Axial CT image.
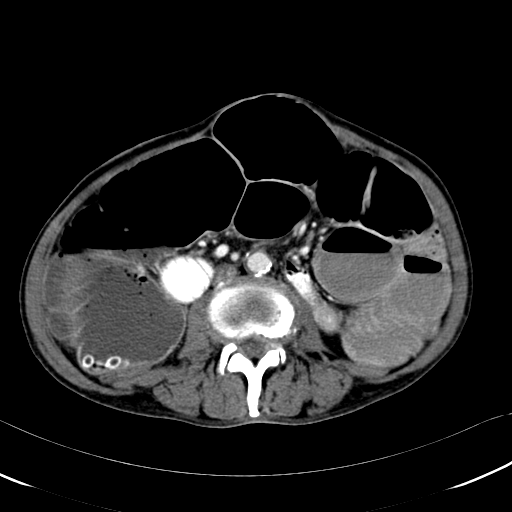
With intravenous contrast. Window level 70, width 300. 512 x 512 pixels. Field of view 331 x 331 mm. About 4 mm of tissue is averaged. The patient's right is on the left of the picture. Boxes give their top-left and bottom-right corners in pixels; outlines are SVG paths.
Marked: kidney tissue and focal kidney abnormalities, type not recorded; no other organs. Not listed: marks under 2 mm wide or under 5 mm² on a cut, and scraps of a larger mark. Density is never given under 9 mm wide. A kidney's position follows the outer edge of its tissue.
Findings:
This slice is less than 3 cm below the level of the kidneys and shows no kidney.